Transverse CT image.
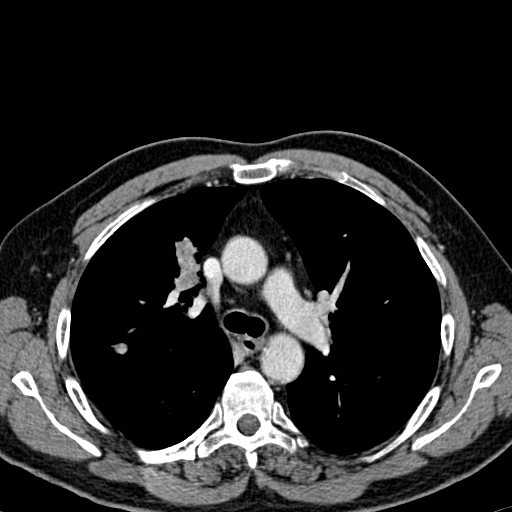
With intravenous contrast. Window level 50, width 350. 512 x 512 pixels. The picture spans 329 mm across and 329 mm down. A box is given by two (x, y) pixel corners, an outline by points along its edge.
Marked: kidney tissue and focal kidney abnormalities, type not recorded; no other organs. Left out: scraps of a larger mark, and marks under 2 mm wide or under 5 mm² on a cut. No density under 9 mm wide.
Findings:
No kidney is on this slice, which lies roughly 14 cm above the level of the kidneys.